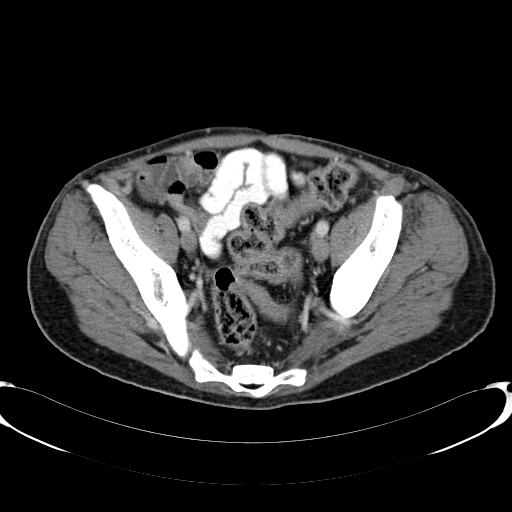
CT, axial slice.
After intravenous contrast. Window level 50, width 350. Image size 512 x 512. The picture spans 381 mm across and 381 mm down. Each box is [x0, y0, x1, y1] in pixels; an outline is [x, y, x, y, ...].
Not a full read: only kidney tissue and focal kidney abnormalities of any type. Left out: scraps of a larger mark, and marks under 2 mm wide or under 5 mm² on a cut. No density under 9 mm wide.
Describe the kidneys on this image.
No kidney is on this slice, which lies about 13 cm below the level of the kidneys.